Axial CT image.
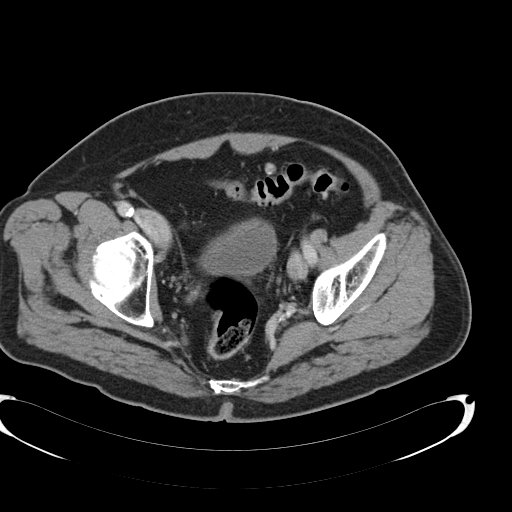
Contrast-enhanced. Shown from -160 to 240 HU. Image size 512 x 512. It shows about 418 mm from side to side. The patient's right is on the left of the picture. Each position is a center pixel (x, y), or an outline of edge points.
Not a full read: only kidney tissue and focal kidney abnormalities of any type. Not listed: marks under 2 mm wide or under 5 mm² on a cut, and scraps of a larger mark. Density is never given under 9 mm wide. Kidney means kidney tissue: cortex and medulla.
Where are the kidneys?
This slice is roughly 12 cm below the level of the kidneys and shows no kidney.
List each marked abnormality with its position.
None.